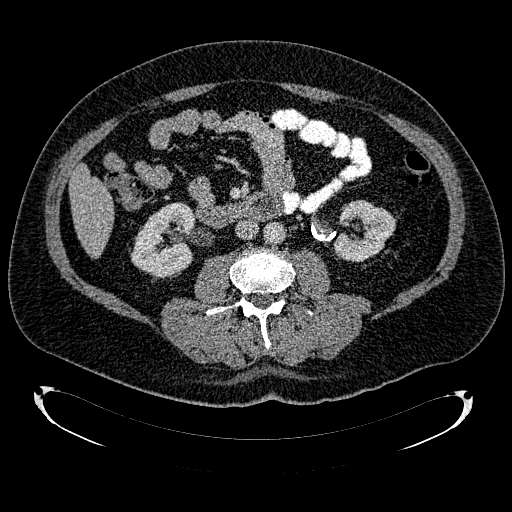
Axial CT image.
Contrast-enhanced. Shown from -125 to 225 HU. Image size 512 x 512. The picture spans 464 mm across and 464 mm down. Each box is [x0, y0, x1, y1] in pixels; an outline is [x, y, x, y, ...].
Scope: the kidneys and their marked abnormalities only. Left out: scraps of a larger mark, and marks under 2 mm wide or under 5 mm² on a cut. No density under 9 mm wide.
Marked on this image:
Right kidney tissue: outline [177, 203, 181, 203, 192, 210, 195, 215, 194, 225, 189, 231, 181, 231, 177, 230, 177, 227, 172, 224, 167, 232, 163, 233, 161, 237, 162, 242, 157, 246, 156, 248, 158, 252, 165, 248, 169, 250, 174, 244, 183, 243, 190, 250, 192, 254, 192, 260, 182, 271, 169, 276, 155, 277, 144, 273, 132, 262, 131, 251, 133, 249, 134, 243, 143, 226, 153, 215, 165, 207]. Left kidney tissue: outline [357, 201, 373, 204, 378, 208, 387, 211, 395, 218, 396, 231, 386, 241, 384, 247, 378, 255, 364, 261, 355, 262, 339, 256, 335, 251, 335, 243, 339, 236, 341, 235, 356, 239, 361, 238, 366, 234, 364, 225, 361, 220, 339, 221, 340, 215, 346, 207, 350, 203].
No lesion is recorded in either kidney on this cut.